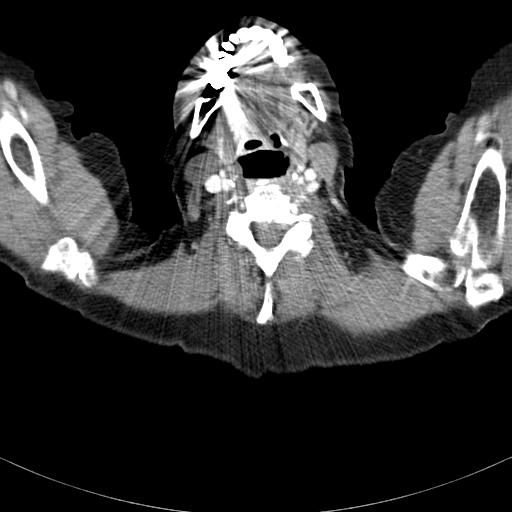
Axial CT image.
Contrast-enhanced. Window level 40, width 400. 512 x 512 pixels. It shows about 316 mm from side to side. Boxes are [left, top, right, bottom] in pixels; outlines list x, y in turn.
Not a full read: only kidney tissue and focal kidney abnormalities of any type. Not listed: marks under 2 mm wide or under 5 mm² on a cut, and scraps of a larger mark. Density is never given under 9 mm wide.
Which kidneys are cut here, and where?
The slice lies above the level of the kidneys, by roughly 21 cm; no kidney tissue is cut.
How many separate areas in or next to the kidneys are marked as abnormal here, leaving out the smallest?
None.